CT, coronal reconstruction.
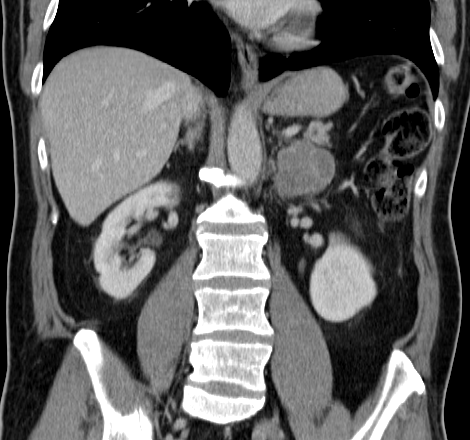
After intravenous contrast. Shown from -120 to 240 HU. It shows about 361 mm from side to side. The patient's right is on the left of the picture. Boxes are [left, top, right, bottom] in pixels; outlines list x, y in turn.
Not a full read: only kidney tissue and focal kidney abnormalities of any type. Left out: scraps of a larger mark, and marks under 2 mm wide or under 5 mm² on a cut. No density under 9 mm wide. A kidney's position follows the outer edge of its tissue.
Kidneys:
Right kidney tissue: outline [157, 182, 167, 182, 169, 184, 172, 184, 176, 188, 176, 204, 173, 207, 158, 207, 156, 209, 149, 209, 145, 212, 141, 219, 134, 219, 126, 227, 125, 235, 120, 247, 122, 268, 127, 270, 137, 261, 139, 255, 146, 248, 153, 251, 154, 262, 150, 272, 133, 294, 128, 298, 117, 300, 108, 295, 102, 289, 99, 283, 99, 274, 96, 270, 93, 257, 95, 242, 102, 231, 103, 224, 107, 216, 115, 207, 128, 196, 142, 188]. Left kidney tissue: outline [332, 235, 341, 235, 344, 239, 356, 247, 364, 255, 371, 267, 371, 272, 375, 282, 376, 292, 374, 300, 371, 302, 370, 305, 362, 309, 350, 320, 339, 324, 325, 320, 315, 309, 310, 296, 311, 273, 315, 263, 327, 249, 330, 243, 330, 237].
No abnormality is recorded in either kidney on this cut.